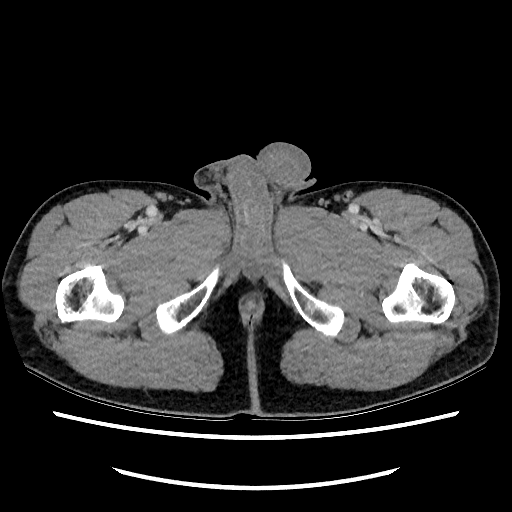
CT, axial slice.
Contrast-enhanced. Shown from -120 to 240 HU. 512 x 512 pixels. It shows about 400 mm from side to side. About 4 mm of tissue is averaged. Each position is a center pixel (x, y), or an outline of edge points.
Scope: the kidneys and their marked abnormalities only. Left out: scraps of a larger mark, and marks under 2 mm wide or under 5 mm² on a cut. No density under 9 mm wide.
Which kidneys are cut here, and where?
No kidney is on this slice, which lies roughly 26 cm below the level of the kidneys.
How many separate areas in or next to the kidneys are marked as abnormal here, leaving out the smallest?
None.